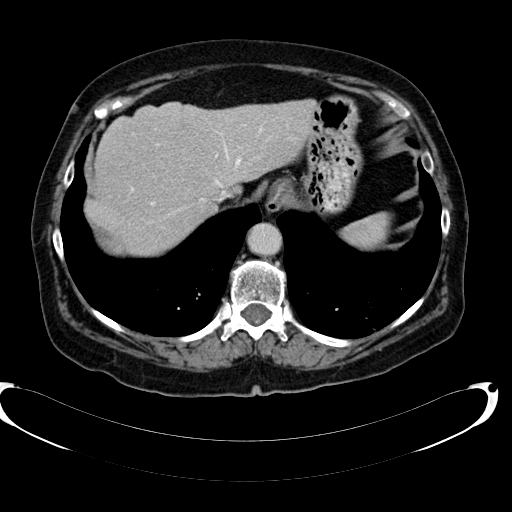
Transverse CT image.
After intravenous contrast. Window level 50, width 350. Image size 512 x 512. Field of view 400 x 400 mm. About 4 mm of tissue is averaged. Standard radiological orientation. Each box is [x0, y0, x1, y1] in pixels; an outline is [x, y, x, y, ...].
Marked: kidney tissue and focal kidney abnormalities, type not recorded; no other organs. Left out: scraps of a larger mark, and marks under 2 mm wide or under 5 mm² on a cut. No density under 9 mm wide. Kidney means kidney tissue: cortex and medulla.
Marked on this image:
No kidney is on this slice, which lies roughly 4 cm above the level of the kidneys.